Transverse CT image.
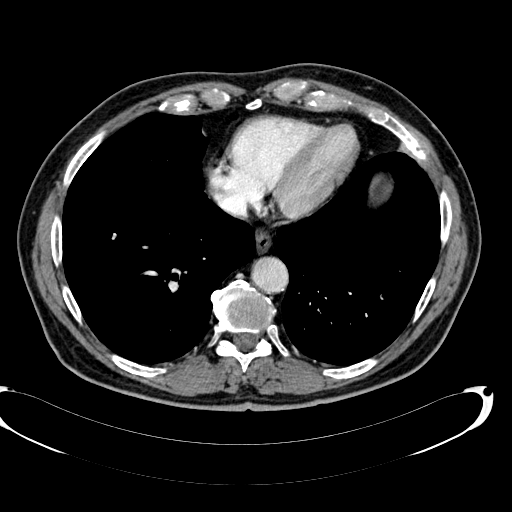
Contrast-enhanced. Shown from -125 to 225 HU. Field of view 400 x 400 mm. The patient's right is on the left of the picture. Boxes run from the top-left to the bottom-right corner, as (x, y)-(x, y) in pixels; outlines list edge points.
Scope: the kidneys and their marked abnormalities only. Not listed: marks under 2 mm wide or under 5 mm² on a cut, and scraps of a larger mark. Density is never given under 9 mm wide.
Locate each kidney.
The slice lies above the level of the kidney, by about 9 cm; no kidney tissue is cut.
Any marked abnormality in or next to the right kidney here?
No.
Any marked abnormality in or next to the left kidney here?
No.